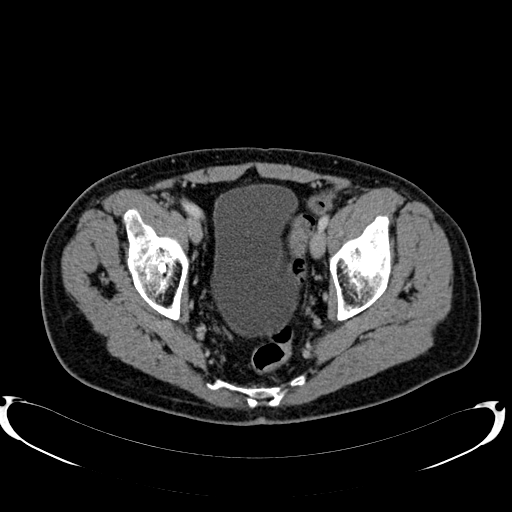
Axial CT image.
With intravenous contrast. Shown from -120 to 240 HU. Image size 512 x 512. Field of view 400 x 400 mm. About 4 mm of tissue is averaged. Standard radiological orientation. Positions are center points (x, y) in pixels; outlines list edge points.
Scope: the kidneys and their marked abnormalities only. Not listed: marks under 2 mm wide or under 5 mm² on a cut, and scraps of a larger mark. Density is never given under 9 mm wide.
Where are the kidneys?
This slice is roughly 14 cm below the level of the kidneys and shows no kidney.
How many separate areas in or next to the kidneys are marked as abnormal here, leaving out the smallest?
None.